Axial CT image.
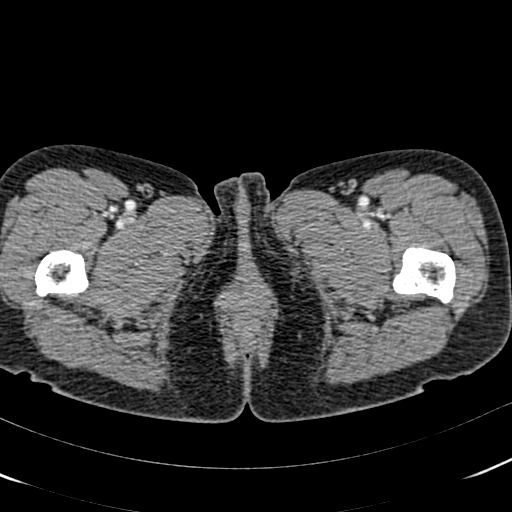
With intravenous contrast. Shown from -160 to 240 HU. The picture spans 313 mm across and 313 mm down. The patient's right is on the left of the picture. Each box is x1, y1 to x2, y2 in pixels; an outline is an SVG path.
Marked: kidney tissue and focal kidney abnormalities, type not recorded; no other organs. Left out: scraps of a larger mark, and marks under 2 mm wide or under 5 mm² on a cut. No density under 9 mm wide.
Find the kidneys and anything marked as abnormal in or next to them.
The slice lies below the level of the kidneys, by about 24 cm; no kidney tissue is cut.